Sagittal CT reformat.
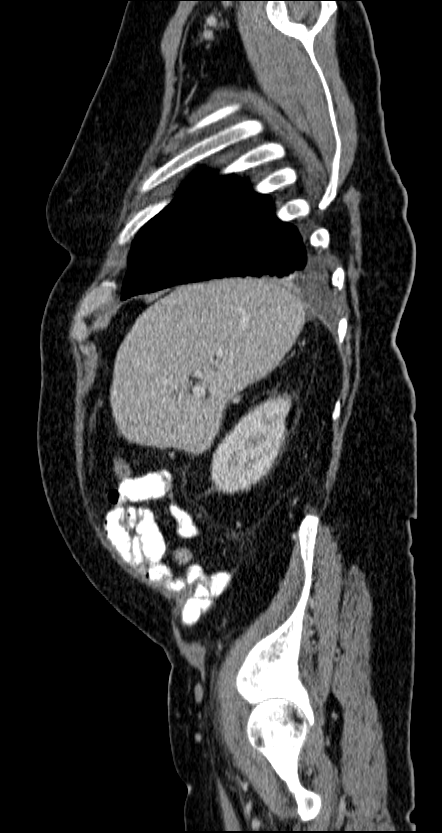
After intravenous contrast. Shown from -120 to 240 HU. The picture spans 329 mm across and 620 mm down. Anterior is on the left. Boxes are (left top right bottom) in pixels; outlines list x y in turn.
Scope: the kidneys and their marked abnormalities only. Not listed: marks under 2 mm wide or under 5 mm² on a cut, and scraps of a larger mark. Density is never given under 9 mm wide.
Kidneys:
Left kidney tissue: (208 395 294 498).
No focal abnormality is marked in the left kidney on this image.